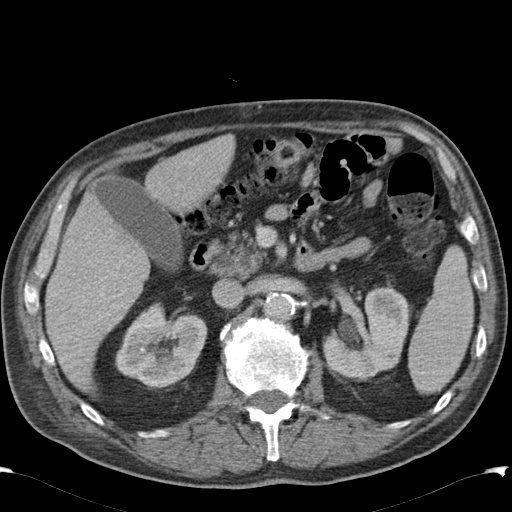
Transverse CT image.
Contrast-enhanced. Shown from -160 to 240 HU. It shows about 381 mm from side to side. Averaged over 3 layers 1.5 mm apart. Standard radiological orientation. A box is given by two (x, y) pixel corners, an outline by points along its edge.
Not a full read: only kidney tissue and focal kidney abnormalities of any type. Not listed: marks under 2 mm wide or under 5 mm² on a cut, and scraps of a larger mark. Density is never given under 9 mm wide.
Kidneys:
The right renal parenchyma is at (113, 300)-(209, 390). The left renal parenchyma is at (320, 286)-(412, 380), cut through its mid portion.
[{"finding": "focal abnormality", "kidney": "left", "notes": "only its edge is cut here", "location": "(320, 336)-(328, 340)"}]
The right kidney shows no marked focal abnormality here.